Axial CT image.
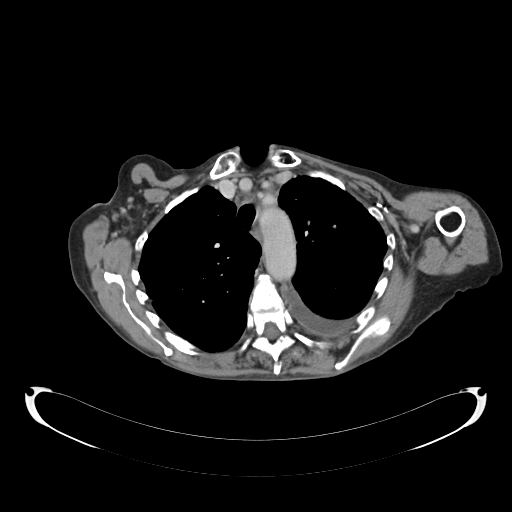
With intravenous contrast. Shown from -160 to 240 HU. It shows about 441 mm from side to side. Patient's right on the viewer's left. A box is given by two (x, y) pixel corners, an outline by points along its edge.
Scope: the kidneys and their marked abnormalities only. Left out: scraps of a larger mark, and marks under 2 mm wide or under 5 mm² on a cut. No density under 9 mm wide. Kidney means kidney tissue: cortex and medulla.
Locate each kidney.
The slice lies above the level of the kidneys, by roughly 17 cm; no kidney tissue is cut.
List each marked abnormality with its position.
None.